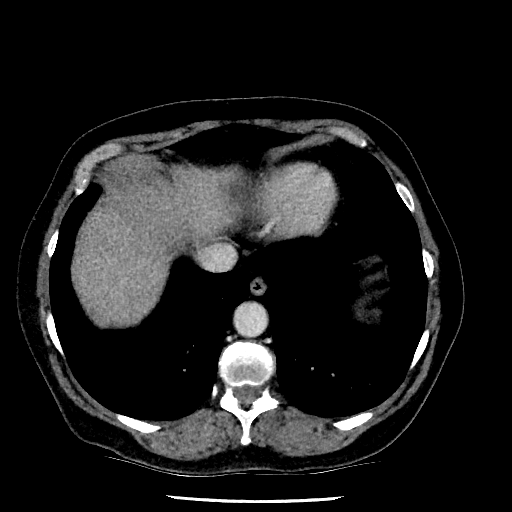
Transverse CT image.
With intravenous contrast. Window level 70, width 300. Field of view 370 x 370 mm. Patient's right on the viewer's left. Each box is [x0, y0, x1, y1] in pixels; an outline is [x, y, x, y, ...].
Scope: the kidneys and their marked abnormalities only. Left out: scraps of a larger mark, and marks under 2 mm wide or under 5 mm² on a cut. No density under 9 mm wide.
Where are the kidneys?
No kidney is on this slice, which lies roughly 5 cm above the level of the kidneys.
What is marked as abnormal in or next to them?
None.